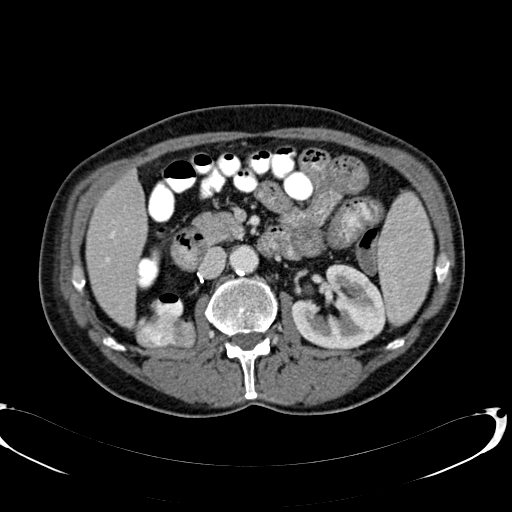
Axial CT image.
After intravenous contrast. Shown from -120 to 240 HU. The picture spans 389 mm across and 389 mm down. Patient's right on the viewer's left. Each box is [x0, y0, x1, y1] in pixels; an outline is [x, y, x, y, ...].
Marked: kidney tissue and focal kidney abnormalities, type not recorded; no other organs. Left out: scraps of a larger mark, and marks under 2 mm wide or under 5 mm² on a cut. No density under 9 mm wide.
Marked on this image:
There is no right kidney. Left kidney tissue: outline [333, 265, 350, 266, 366, 275, 370, 281, 378, 288, 384, 303, 385, 322, 382, 332, 372, 340, 368, 341, 366, 344, 355, 347, 354, 349, 328, 349, 327, 347, 322, 347, 313, 344, 312, 342, 308, 341, 306, 338, 303, 337, 303, 335, 297, 329, 293, 318, 292, 309, 297, 301, 312, 301, 314, 304, 317, 305, 319, 314, 325, 319, 327, 319, 328, 317, 334, 317, 335, 319, 339, 320, 341, 318, 340, 312, 336, 307, 336, 300, 338, 296, 337, 293, 332, 290, 328, 280, 326, 279, 326, 270], at the level of its interpolar region.
Left renal focal lesion, at [365, 281, 370, 287]; smaller than 5 mm in this plane.